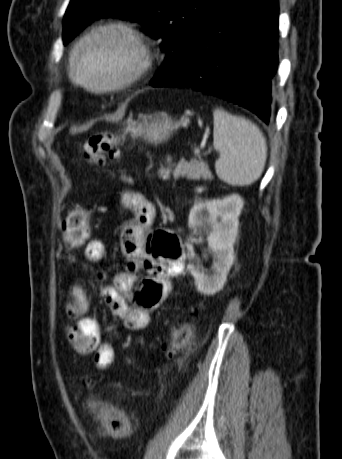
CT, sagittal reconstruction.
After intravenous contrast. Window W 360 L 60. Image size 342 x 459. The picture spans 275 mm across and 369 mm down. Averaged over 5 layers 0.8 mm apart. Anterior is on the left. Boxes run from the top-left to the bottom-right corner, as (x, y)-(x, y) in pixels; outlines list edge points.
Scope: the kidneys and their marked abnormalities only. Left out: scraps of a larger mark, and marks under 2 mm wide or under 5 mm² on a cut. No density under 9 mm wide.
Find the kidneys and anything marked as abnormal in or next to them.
Left kidney tissue: outline (231, 194) (238, 194) (244, 200) (244, 207) (239, 220) (239, 234) (235, 246) (235, 262) (231, 268) (224, 288) (214, 296) (204, 296) (196, 288) (194, 279) (190, 274) (188, 265) (193, 265) (192, 269) (196, 271) (198, 271) (200, 267) (206, 271) (210, 272) (213, 267) (214, 257) (209, 249) (206, 236) (204, 234) (203, 236) (194, 236) (190, 231) (188, 225) (189, 214) (192, 207) (196, 203) (201, 203) (203, 200) (206, 199) (221, 198).
- The left kidney has a lesion of 13 by 10 mm, anterior lower third, at (188, 256)-(203, 272); average density 15 HU, darker than the nearby kidney tissue (about 95 HU).
- The left kidney has a lesion of 6 by 4 mm, anterior part, at (194, 197)-(204, 204).
- The left kidney has a lesion of 11 by 9 mm, anterior part, at (195, 205)-(210, 219).
- Lesion of the left kidney, at (215, 215)-(223, 223); smaller than 5 mm in this plane.